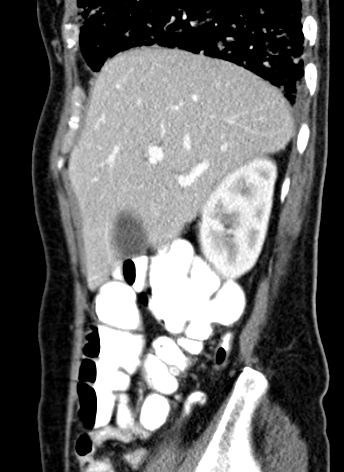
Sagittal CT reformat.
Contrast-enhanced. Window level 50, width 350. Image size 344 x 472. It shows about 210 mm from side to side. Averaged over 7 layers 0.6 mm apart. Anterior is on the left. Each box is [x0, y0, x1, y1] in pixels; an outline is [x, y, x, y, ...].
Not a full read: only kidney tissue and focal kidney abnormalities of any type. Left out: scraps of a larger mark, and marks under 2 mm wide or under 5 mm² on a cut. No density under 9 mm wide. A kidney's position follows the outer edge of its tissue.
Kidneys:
Right kidney [198, 156, 279, 284].
No focal abnormality is marked in the right kidney on this image.